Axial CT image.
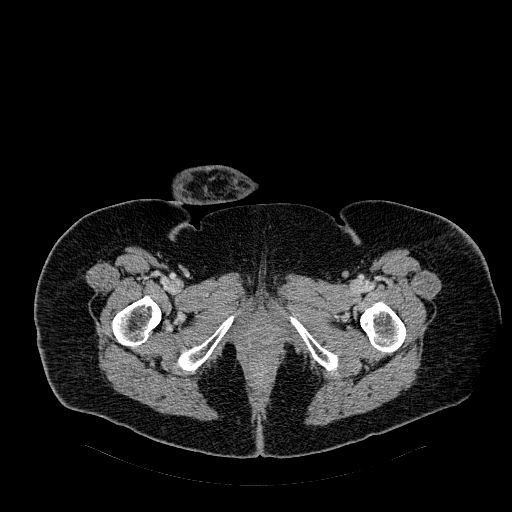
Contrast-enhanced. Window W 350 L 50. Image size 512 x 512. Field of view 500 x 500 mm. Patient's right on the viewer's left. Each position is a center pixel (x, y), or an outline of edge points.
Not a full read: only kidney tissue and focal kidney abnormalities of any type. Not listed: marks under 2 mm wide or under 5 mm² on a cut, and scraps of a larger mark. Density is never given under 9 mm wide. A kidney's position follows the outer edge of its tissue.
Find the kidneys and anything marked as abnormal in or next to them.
This slice is roughly 27 cm below the level of the kidneys and shows no kidney.